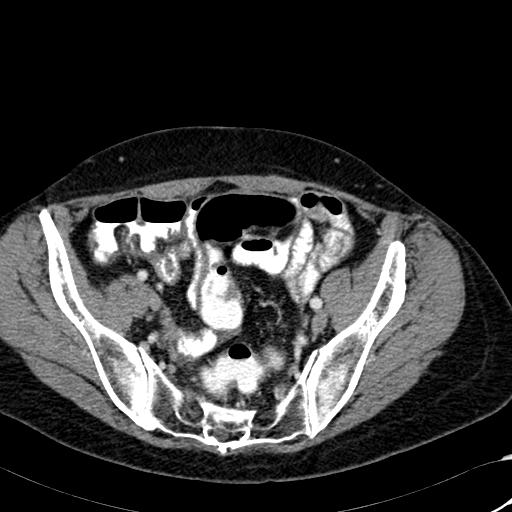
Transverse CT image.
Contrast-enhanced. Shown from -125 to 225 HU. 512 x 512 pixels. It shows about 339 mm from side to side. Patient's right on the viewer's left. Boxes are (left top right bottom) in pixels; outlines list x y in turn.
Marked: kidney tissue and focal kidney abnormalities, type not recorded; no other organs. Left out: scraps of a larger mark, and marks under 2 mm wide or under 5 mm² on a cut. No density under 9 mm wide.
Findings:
The slice lies below the level of the kidney, by roughly 10 cm; no kidney tissue is cut.